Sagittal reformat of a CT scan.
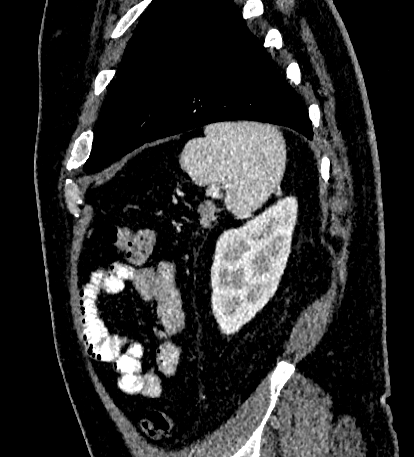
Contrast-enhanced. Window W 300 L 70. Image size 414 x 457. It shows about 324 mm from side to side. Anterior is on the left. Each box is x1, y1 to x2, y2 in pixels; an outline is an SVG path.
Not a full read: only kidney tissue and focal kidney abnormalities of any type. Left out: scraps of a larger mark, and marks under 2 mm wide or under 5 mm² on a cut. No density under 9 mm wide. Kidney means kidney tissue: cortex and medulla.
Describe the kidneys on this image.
Left kidney tissue: outline M290 197L295 198L294 204L296 207L295 222L293 230L291 232V250L283 271L278 279L275 290L264 305L253 314L241 327L232 331H227L220 326L218 319L213 311L214 291L212 285V273L216 261L215 251L218 241L225 232L229 230L242 228L250 220L259 217L271 208L281 204Z.
No lesion is recorded in the left kidney on this cut.